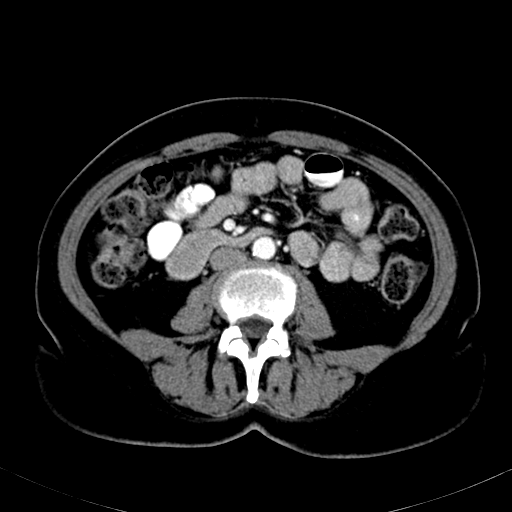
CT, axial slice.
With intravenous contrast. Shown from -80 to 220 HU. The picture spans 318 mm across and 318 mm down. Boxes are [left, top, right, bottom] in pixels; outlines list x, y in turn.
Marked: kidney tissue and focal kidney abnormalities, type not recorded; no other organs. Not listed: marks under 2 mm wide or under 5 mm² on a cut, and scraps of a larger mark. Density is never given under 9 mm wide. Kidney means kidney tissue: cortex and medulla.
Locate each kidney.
The slice lies below the level of the kidneys, by less than 3 cm; no kidney tissue is cut.
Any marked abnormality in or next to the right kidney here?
No.
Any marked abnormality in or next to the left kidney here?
No.